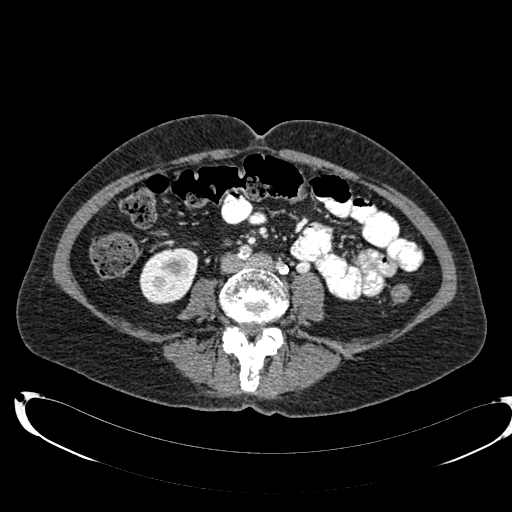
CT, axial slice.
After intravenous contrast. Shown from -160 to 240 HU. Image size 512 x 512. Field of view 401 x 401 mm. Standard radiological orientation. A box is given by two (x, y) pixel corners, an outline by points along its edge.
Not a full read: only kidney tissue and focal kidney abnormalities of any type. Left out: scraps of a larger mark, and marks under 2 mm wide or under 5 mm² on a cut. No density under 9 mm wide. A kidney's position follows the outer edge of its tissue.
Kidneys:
Right kidney tissue: outline (178, 248) (185, 248) (192, 251) (195, 253) (194, 254) (197, 257) (197, 266) (194, 279) (191, 282) (191, 286) (189, 284) (182, 296) (172, 301) (159, 302) (149, 298) (144, 292) (142, 286) (142, 276) (147, 265) (153, 258) (158, 255) (157, 254), cut through its lower third. The left kidney is not seen on this cut.
No lesion is recorded in the right kidney on this cut.